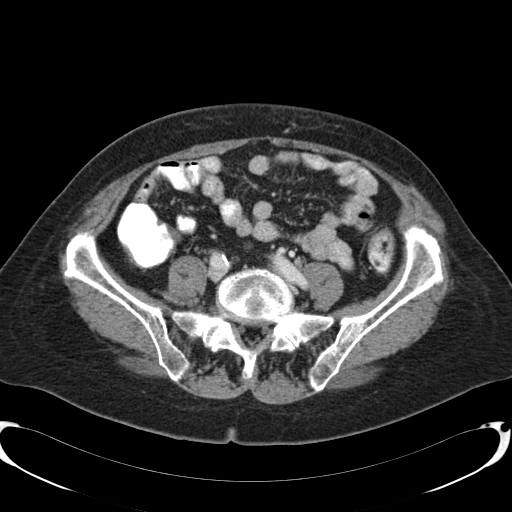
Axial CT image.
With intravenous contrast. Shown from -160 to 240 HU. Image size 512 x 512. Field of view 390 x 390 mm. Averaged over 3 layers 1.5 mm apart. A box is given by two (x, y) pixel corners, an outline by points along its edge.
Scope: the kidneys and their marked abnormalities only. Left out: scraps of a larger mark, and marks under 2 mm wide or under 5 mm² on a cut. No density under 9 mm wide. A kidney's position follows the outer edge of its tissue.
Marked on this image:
No kidney is on this slice, which lies roughly 5 cm below the level of the kidney.